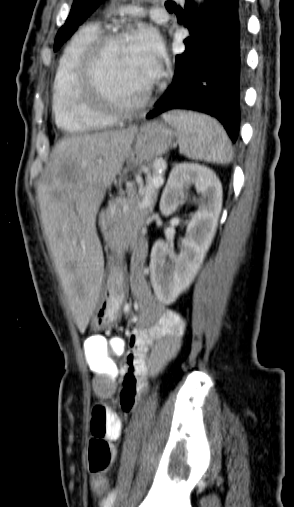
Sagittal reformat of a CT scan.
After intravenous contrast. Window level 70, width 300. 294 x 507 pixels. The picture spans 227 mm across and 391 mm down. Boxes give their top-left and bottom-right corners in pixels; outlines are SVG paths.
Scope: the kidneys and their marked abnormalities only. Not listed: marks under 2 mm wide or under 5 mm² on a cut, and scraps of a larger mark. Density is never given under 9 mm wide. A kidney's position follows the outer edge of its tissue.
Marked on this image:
The left renal parenchyma is at x1=148 y1=161 x2=225 y2=307.
No focal abnormality is marked in the left kidney on this image.